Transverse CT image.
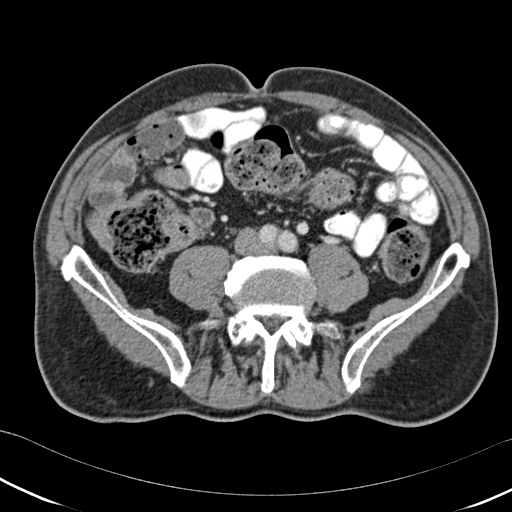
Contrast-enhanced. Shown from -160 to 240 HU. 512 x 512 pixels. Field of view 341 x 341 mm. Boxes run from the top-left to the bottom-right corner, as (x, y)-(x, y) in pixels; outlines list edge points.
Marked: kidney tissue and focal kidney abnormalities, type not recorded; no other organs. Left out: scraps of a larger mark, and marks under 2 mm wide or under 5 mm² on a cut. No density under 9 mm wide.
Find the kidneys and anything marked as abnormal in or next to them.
No kidney is on this slice, which lies about 4 cm below the level of the kidneys.